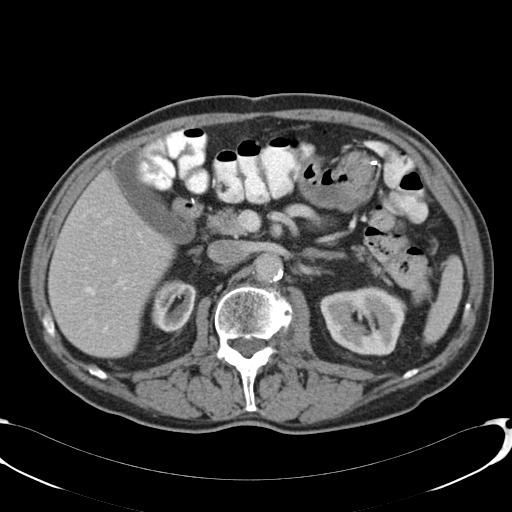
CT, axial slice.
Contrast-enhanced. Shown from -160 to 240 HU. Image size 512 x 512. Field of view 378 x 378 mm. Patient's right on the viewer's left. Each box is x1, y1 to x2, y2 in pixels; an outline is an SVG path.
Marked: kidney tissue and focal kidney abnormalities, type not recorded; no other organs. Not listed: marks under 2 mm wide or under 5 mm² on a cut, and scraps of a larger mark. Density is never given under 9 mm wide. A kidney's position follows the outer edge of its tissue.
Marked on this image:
The right renal parenchyma is at x1=151 y1=280 x2=198 y2=334, at the level of its upper third. The left renal parenchyma is at x1=319 y1=285 x2=407 y2=357.
No focal abnormality is marked in either kidney on this image.